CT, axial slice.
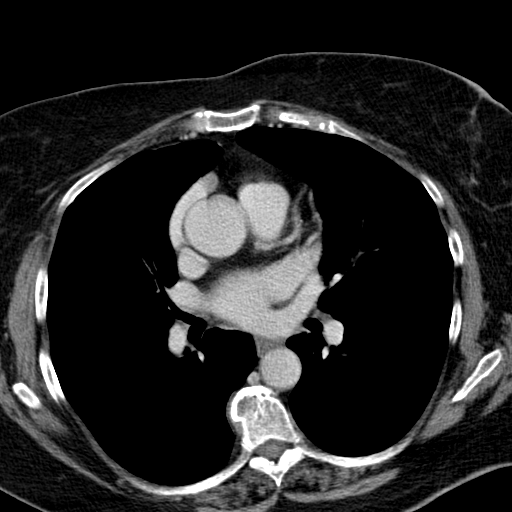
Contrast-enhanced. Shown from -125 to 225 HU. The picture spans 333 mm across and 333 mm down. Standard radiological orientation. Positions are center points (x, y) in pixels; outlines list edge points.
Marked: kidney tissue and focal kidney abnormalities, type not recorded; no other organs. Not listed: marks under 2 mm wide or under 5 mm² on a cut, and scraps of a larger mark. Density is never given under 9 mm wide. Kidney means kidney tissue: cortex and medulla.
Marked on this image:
The slice lies above the level of the kidneys, by about 13 cm; no kidney tissue is cut.